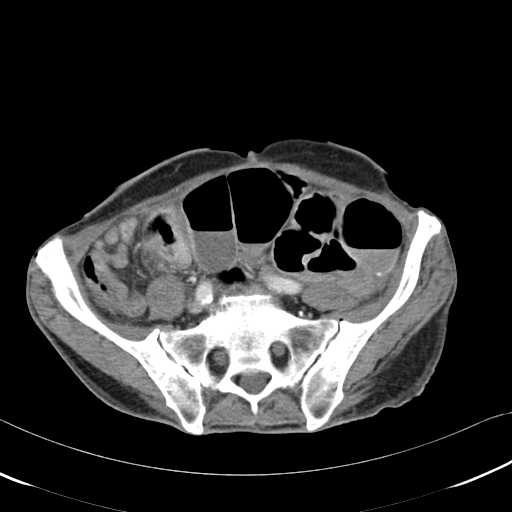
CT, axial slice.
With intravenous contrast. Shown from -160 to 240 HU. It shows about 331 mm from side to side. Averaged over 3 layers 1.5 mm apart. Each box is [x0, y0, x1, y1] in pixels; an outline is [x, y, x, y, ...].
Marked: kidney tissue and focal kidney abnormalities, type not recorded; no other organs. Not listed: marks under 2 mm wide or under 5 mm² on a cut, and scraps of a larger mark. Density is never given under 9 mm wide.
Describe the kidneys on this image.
No kidney is on this slice, which lies about 10 cm below the level of the kidneys.